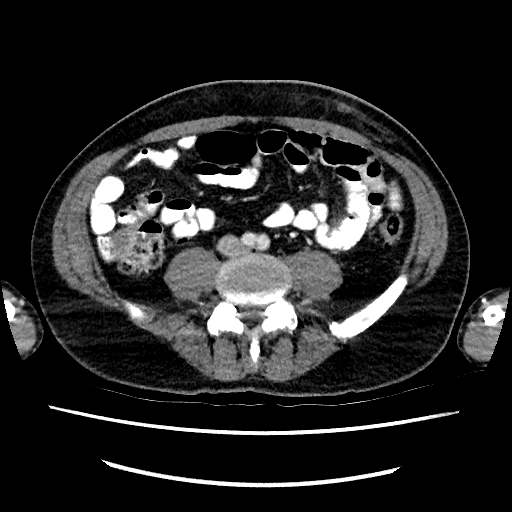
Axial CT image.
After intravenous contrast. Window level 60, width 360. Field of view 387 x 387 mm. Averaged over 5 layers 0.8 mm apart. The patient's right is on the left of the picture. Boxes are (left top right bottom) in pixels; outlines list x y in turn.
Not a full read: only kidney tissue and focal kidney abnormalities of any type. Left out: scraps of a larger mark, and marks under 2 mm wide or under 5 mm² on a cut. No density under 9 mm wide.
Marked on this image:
No kidney is on this slice, which lies about 4 cm below the level of the kidney.